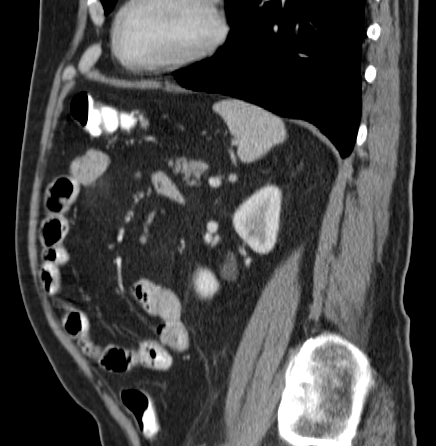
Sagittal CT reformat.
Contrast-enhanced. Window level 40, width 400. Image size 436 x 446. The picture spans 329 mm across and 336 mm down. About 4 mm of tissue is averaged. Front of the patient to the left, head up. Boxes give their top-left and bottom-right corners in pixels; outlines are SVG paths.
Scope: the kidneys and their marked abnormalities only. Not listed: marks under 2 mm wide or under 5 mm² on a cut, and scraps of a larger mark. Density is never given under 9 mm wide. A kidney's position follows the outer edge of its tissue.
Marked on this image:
Left kidney tissue: in two parts, outline M200 269H207L213 273L215 275L216 280L219 286L217 288L216 292L210 297H201L196 291L195 276L197 271Z and outline M268 184L276 186L281 192L279 228L276 242L273 248L265 254H259L250 249L249 246L238 236L234 228L233 217L238 207L247 198L257 190Z.
No abnormality is recorded in the left kidney on this cut.